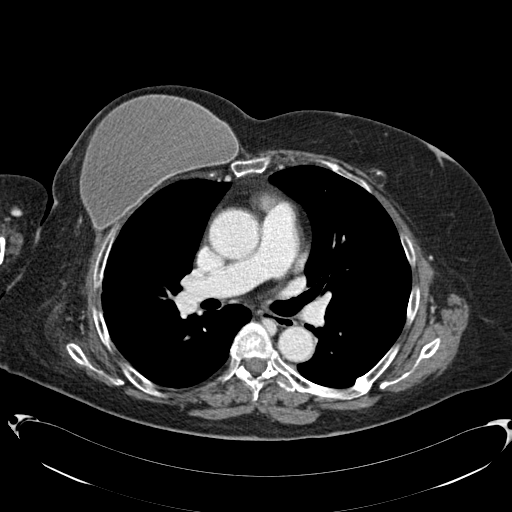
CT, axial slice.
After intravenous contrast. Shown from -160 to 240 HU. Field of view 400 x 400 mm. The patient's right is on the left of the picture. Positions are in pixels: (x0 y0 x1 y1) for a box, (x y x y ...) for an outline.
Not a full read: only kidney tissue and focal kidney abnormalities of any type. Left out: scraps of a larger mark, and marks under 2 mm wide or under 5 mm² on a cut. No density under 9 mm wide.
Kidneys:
This slice is about 15 cm above the level of the kidneys and shows no kidney.